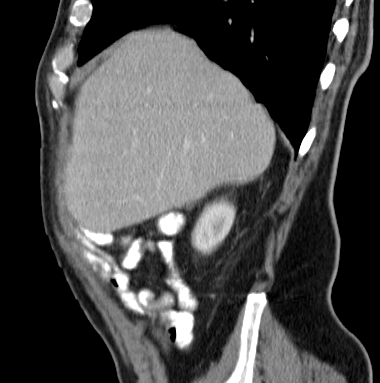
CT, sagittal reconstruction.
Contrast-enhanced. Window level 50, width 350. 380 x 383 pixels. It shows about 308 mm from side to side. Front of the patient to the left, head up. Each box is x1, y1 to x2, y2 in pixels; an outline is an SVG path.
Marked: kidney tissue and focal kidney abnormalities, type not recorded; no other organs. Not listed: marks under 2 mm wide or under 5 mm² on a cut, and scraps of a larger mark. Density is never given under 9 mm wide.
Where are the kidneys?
Right kidney tissue: outline M215 203H227L232 206V209L236 213L224 241L219 246L205 253L194 247L193 233L207 206Z.
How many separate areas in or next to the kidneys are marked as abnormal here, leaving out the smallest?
None.
The right kidney shows no marked lesion here.